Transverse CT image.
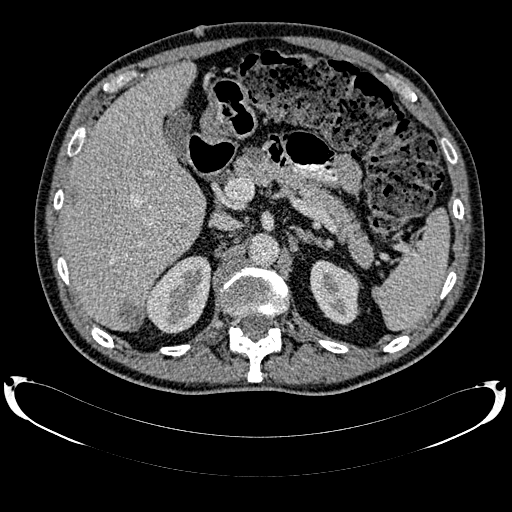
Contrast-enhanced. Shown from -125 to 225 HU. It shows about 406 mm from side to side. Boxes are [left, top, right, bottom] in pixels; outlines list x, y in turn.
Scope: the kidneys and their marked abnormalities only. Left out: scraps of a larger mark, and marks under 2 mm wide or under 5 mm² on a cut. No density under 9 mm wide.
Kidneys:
Right kidney tissue: outline [194, 257, 201, 257, 205, 259, 211, 268, 210, 288, 204, 308, 197, 320, 189, 326, 187, 328, 188, 329, 179, 333, 165, 333, 149, 317, 149, 302, 151, 295, 160, 281, 169, 271, 180, 262]; the slice crosses its upper pole. Left kidney tissue: outline [319, 260, 335, 264, 348, 271, 356, 278, 358, 282, 358, 314, 354, 322, 350, 324, 336, 323, 320, 309, 314, 299, 310, 284, 311, 268]; the slice crosses its upper pole.
No abnormality is recorded in either kidney on this cut.